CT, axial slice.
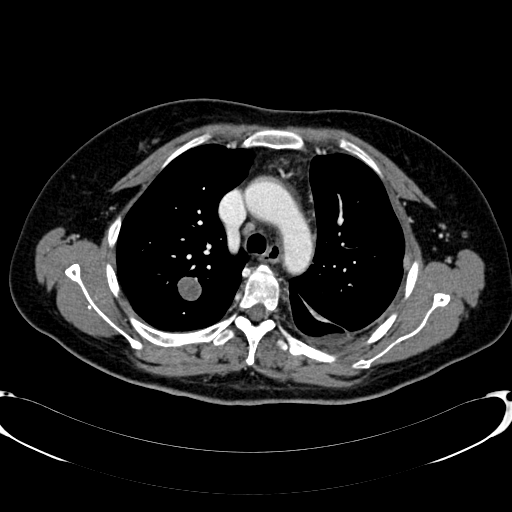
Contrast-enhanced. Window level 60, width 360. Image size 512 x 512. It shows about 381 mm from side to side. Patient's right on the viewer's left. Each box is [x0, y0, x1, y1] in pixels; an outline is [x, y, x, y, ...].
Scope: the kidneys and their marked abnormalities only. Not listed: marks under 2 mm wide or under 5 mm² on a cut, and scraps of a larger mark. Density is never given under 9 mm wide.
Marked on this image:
The slice lies above the level of the kidneys, by about 15 cm; no kidney tissue is cut.